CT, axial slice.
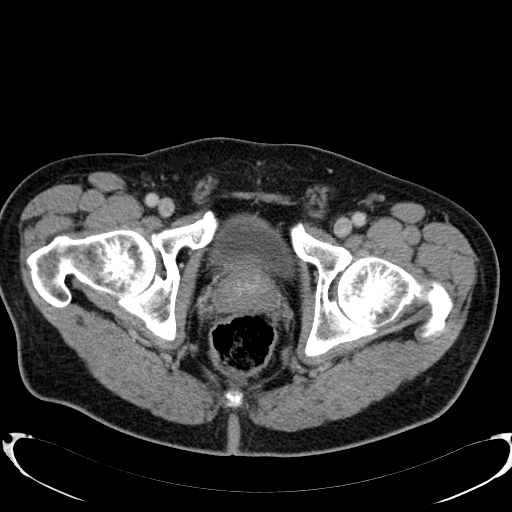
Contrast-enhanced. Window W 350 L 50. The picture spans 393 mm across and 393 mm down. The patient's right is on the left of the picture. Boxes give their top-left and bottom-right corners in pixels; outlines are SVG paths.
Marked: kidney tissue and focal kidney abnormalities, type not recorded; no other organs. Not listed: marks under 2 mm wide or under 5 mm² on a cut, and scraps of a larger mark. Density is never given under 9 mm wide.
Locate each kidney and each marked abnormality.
This slice is about 18 cm below the level of the kidneys and shows no kidney.